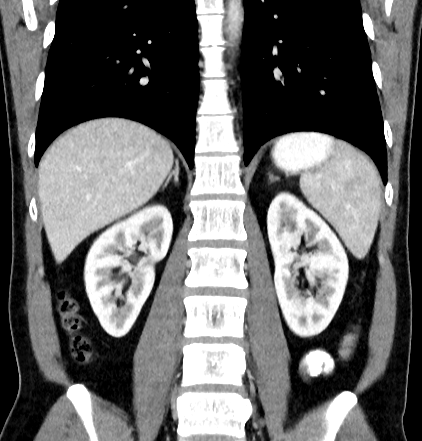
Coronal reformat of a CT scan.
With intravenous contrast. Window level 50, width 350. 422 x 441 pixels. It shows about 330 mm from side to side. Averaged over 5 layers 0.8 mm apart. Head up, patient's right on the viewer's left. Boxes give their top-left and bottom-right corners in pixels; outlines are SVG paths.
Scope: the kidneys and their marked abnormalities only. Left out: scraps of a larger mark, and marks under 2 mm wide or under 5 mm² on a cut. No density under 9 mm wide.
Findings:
The right renal parenchyma is at x1=82 y1=203 x2=175 y2=339. Left kidney tissue: x1=265 y1=191 x2=351 y2=339.
No focal lesion is recorded in either kidney on this cut.